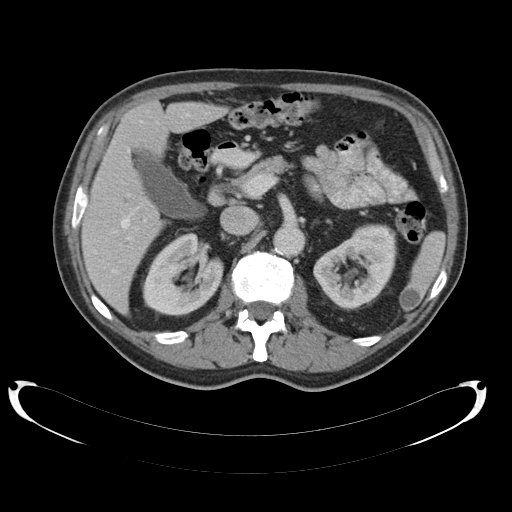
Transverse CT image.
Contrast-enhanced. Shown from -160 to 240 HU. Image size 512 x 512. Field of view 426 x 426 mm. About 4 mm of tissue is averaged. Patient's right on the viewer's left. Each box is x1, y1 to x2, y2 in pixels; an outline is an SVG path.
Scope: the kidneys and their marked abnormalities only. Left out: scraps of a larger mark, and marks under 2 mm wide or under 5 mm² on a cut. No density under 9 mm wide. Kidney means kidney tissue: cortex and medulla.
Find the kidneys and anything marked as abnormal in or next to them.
Right kidney tissue: x1=142 y1=233 x2=225 y2=317, at the level of its mid portion. Left kidney x1=312 y1=223 x2=398 y2=310.
| Finding and side | Description | Size on this cut | Attenuation | Position |
|---|---|---|---|---|
| focal abnormality, left kidney | anterolateral part | 5 x 4 mm | - | x1=388 y1=229 x2=395 y2=236 |
The right kidney shows no marked focal abnormality here.